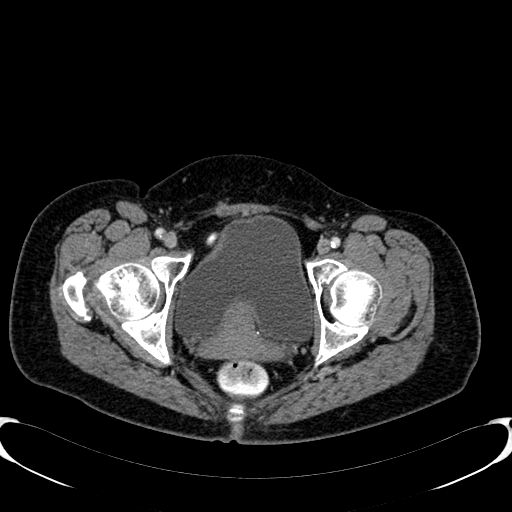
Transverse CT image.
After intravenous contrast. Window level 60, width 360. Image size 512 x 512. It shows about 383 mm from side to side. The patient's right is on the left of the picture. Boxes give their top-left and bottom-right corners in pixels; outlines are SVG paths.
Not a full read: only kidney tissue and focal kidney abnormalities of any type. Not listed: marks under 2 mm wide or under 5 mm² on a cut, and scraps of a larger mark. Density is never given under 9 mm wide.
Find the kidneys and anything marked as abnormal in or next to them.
This slice is roughly 16 cm below the level of the kidneys and shows no kidney.